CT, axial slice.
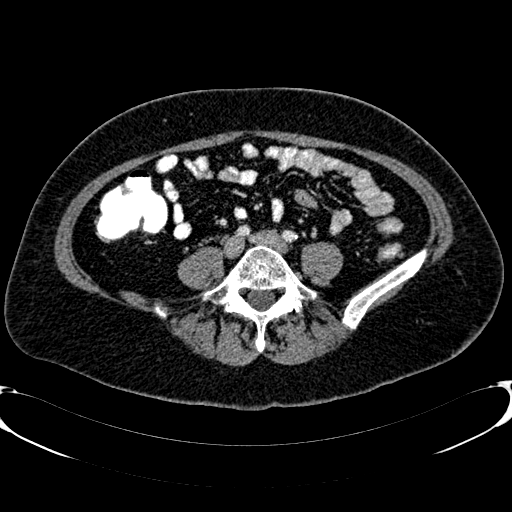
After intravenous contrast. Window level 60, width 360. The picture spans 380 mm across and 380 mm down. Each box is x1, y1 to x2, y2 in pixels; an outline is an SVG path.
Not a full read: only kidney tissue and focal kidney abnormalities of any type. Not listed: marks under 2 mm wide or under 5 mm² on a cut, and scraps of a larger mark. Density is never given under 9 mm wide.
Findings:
The slice lies below the level of the kidney, by less than 3 cm; no kidney tissue is cut.